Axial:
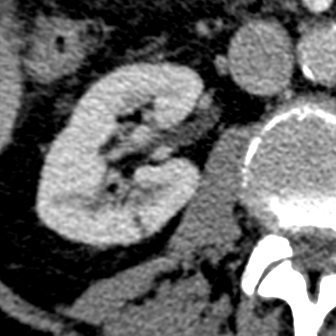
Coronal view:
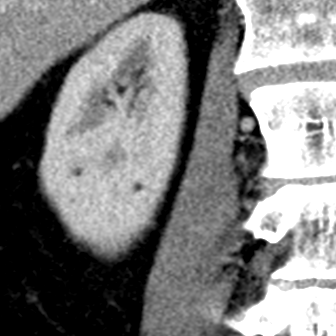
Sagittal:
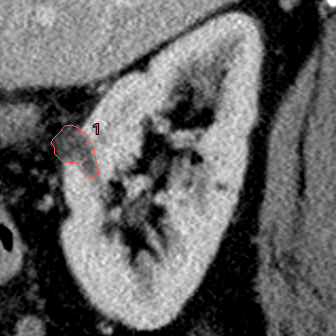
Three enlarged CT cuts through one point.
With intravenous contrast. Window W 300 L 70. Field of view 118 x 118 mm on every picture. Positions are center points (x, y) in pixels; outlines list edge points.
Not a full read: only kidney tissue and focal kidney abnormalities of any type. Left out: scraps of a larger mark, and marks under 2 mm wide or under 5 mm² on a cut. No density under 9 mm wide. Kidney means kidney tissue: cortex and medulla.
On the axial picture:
Right kidney tissue: outline (170, 63) (191, 68) (201, 76) (201, 98) (189, 115) (182, 120) (151, 118) (141, 111) (129, 113) (123, 116) (116, 123) (112, 137) (107, 144) (99, 150) (99, 153) (105, 162) (107, 170) (107, 178) (101, 187) (101, 191) (104, 194) (114, 196) (127, 189) (137, 176) (145, 173) (150, 168) (169, 157) (189, 158) (200, 168) (202, 174) (200, 189) (185, 206) (183, 211) (170, 224) (124, 246) (100, 247) (97, 245) (80, 245) (44, 227) (37, 217) (37, 194) (44, 163) (53, 143) (68, 127) (71, 115) (84, 92) (91, 88) (99, 79) (124, 66) (159, 65), cut through its middle third.
Focal lesion of the right kidney, at center (67, 105); seen only at its margin on this cut.
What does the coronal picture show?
Right kidney tissue: outline (141, 12) (153, 12) (172, 17) (184, 27) (183, 43) (187, 55) (186, 89) (183, 98) (180, 143) (170, 177) (171, 190) (149, 216) (140, 234) (129, 245) (117, 249) (92, 249) (82, 243) (69, 222) (42, 189) (39, 178) (40, 165) (47, 145) (48, 132) (54, 117) (54, 107) (75, 63) (85, 51) (106, 38) (137, 13).
Right renal focal lesion, at center (78, 171); under 5 mm on this cut.
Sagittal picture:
Right kidney tissue: outline (226, 12) (242, 13) (257, 27) (263, 54) (259, 88) (257, 92) (257, 110) (247, 136) (249, 151) (248, 166) (227, 218) (220, 244) (199, 286) (171, 323) (156, 330) (136, 330) (115, 316) (100, 310) (90, 302) (64, 253) (63, 223) (68, 217) (68, 213) (65, 207) (63, 162) (67, 160) (79, 161) (88, 174) (95, 176) (96, 168) (92, 149) (87, 138) (81, 132) (81, 125) (94, 112) (107, 89) (124, 79) (140, 73) (154, 56) (182, 36).
1. Focal lesion of the right kidney, anterior middle third, 20 by 12 mm.
Marked but not outlined on the picture:
Right renal focal lesion, at center (222, 187); smaller than 5 mm in this plane.